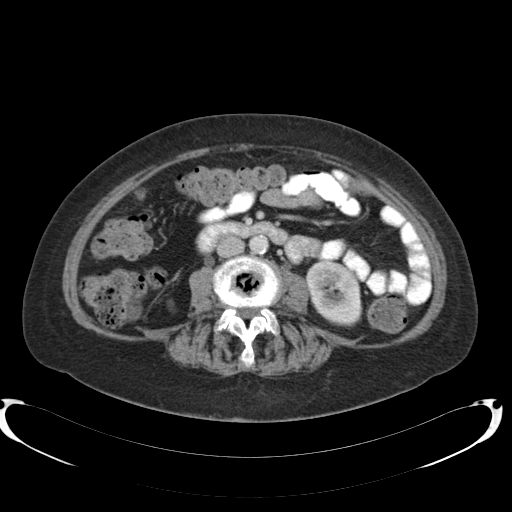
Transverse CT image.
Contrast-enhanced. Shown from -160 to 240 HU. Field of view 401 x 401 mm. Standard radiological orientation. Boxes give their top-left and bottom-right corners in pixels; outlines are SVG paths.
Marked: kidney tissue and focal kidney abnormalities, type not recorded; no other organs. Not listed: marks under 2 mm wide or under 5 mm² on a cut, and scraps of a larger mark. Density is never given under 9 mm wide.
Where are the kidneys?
This cut lies at the very end of the right kidney. Left kidney x1=304 y1=260 x2=363 y2=326, at the level of its lower third.
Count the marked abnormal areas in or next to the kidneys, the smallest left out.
None.
No focal abnormality is marked in the left kidney on this image.